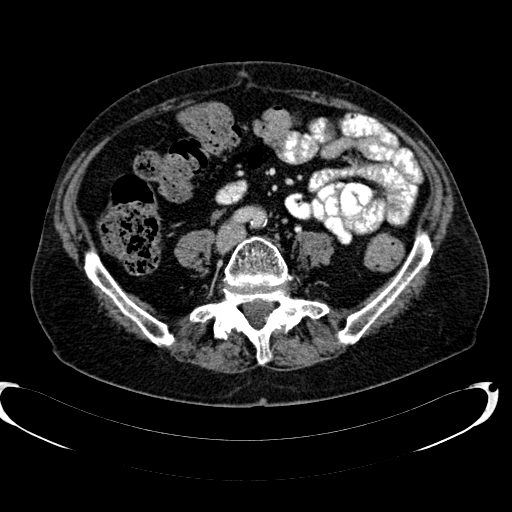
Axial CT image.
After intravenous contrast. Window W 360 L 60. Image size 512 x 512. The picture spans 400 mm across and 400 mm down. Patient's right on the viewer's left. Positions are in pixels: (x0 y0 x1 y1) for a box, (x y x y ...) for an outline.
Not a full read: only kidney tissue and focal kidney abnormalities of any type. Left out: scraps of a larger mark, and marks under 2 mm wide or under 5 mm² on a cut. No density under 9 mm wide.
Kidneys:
This slice is less than 3 cm below the level of the kidneys and shows no kidney.